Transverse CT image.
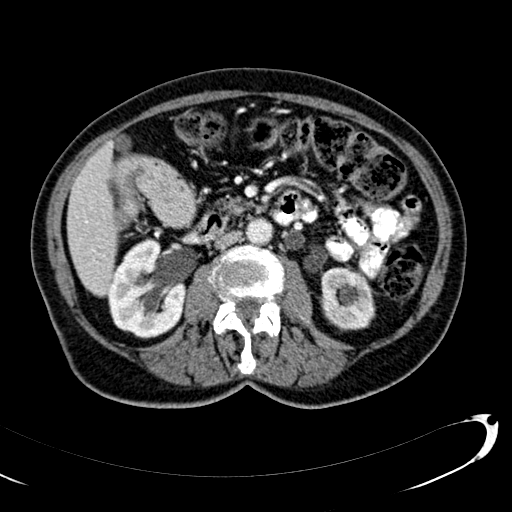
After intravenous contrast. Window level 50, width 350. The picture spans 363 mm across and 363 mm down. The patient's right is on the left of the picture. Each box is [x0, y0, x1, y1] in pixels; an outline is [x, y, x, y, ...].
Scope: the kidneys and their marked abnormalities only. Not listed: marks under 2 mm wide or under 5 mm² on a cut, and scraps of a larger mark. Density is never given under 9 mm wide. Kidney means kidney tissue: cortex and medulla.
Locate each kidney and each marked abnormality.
Right kidney tissue: outline [148, 240, 157, 241, 159, 244, 159, 254, 157, 260, 155, 261, 155, 267, 152, 270, 152, 272, 148, 272, 147, 274, 143, 274, 141, 276, 142, 284, 151, 284, 150, 291, 146, 292, 140, 298, 140, 301, 144, 305, 145, 311, 157, 313, 161, 312, 165, 298, 173, 286, 179, 284, 183, 285, 185, 288, 185, 298, 182, 306, 182, 315, 179, 318, 178, 323, 172, 329, 167, 330, 165, 333, 159, 334, 158, 336, 142, 337, 137, 336, 136, 334, 133, 334, 130, 331, 120, 329, 114, 323, 110, 309, 109, 286, 111, 281, 113, 280, 114, 272, 120, 266, 121, 262, 124, 260, 124, 257, 128, 252, 132, 250, 135, 245, 143, 243, 144, 241]; the slice crosses its middle third. Left kidney tissue: outline [333, 268, 347, 268, 351, 271, 358, 272, 371, 286, 372, 298, 374, 299, 375, 315, 372, 318, 370, 324, 364, 329, 341, 329, 340, 327, 331, 323, 324, 315, 322, 278, 323, 275, 329, 269]; the slice crosses its lower third.
No focal abnormality is recorded in either kidney on this cut.